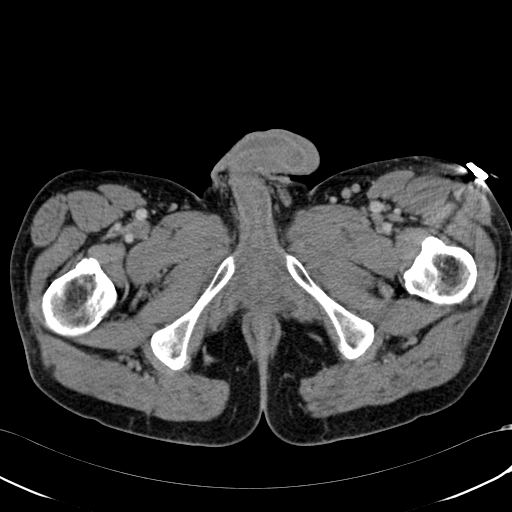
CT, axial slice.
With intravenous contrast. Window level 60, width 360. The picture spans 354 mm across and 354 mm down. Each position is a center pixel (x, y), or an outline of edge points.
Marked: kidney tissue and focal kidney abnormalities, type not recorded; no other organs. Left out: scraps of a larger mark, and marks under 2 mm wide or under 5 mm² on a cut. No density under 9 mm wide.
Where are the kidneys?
This slice is about 22 cm below the level of the kidneys and shows no kidney.
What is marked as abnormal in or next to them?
None.